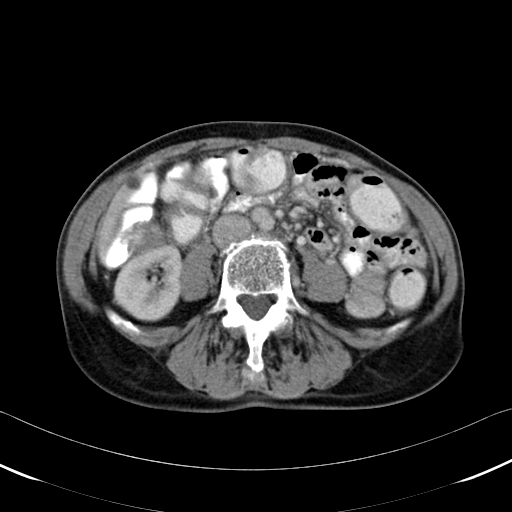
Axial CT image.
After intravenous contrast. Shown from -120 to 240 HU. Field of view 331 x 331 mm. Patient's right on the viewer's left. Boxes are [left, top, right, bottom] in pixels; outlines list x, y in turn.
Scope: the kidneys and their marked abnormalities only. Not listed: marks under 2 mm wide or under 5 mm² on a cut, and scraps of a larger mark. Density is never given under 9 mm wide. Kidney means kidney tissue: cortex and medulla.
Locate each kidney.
Right kidney [112, 243, 183, 322]. The left kidney is not seen on this cut.
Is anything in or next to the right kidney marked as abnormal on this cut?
No. No focal abnormality is marked in the right kidney on this image.
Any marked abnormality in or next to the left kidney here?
No.